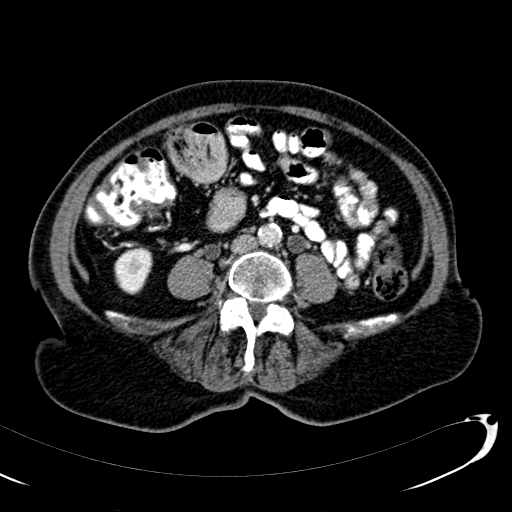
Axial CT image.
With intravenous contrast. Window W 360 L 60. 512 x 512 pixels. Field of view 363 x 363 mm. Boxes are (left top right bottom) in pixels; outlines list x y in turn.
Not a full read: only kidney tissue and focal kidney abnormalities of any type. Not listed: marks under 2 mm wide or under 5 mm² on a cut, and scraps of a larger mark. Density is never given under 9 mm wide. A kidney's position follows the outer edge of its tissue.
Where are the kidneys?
The right renal parenchyma is at (114 246 154 295), at the level of its lower pole. No left kidney on this image.
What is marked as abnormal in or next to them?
The right kidney shows no marked focal lesion here.